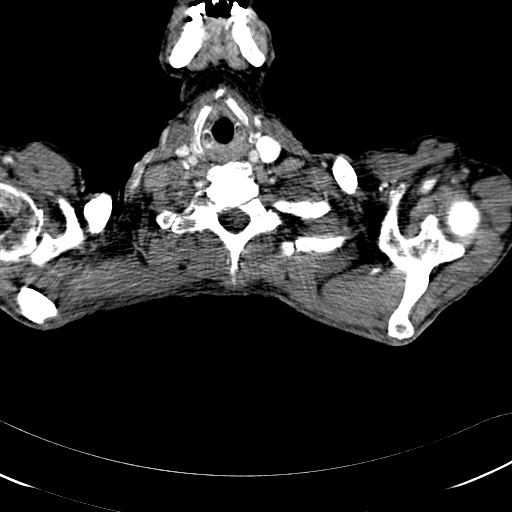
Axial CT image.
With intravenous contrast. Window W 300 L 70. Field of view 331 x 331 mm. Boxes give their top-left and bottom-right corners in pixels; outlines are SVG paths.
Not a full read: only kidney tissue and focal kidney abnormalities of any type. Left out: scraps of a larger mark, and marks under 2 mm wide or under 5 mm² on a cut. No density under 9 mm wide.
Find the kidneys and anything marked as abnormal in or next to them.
This slice is about 24 cm above the level of the kidneys and shows no kidney.